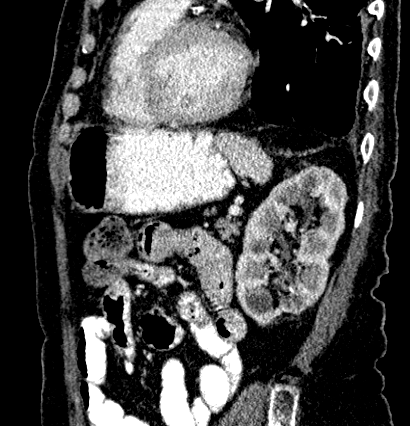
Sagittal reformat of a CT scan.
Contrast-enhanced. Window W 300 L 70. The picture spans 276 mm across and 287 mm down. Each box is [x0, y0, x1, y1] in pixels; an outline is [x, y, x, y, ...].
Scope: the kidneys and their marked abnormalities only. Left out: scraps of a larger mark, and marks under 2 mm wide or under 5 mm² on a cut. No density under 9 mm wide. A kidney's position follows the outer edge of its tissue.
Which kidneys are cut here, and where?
Left kidney [233, 162, 349, 327].
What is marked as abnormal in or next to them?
22 mm focal abnormality of the left kidney, anterior lower pole, outline [247, 294, 267, 295, 269, 299, 271, 300, 271, 307, 274, 312, 273, 313, 266, 313, 262, 315, 255, 315, 251, 313, 247, 307, 246, 302, 246, 295]; attenuation near 15 HU, hypodense to the adjacent parenchyma (110 HU).
8 mm focal abnormality of the left kidney, anterior interpolar region, at [250, 243, 263, 255].
Focal abnormality of the left kidney, upper pole, 13 mm, at [301, 175, 320, 193]; average density 30 HU, lower than the kidney tissue beside it (about 100 HU).